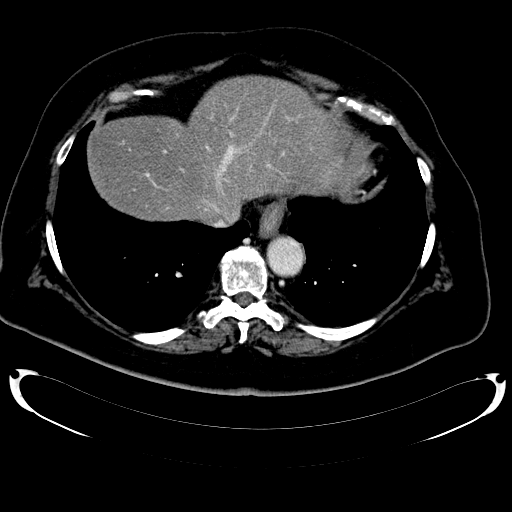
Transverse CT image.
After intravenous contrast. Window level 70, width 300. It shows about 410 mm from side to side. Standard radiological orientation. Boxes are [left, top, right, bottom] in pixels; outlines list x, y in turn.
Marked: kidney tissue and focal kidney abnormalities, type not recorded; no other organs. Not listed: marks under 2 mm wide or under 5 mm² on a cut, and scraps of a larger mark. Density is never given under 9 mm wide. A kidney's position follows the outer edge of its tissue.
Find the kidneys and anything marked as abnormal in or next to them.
The slice lies above the level of the kidney, by about 9 cm; no kidney tissue is cut.